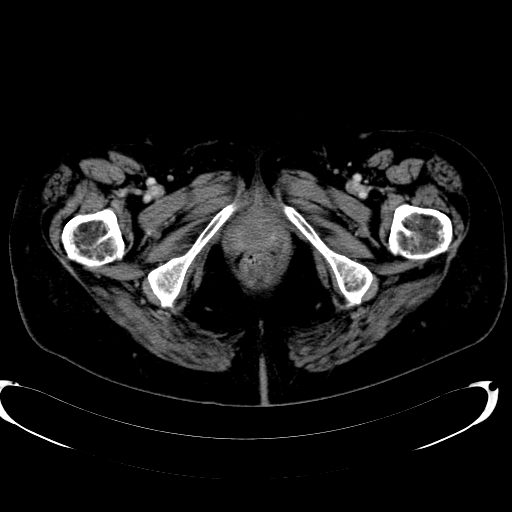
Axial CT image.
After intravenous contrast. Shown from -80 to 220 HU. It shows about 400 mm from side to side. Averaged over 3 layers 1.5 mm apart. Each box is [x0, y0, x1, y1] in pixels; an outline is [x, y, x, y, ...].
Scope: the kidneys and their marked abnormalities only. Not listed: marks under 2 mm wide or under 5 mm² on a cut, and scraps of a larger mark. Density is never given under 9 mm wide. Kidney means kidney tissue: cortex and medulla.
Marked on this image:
No kidney is on this slice, which lies about 18 cm below the level of the kidneys.